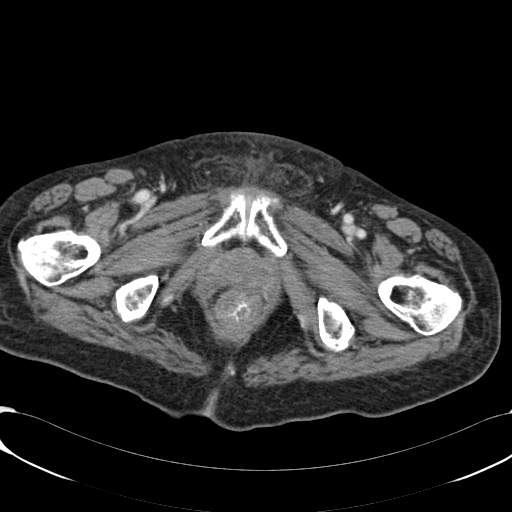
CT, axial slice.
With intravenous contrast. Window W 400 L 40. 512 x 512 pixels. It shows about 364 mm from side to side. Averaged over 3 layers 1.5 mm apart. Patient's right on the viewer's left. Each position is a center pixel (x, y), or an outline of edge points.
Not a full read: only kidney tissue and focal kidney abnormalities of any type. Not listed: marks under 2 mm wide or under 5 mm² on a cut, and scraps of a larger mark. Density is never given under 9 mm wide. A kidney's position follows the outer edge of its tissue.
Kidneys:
No kidney is on this slice, which lies about 18 cm below the level of the kidneys.